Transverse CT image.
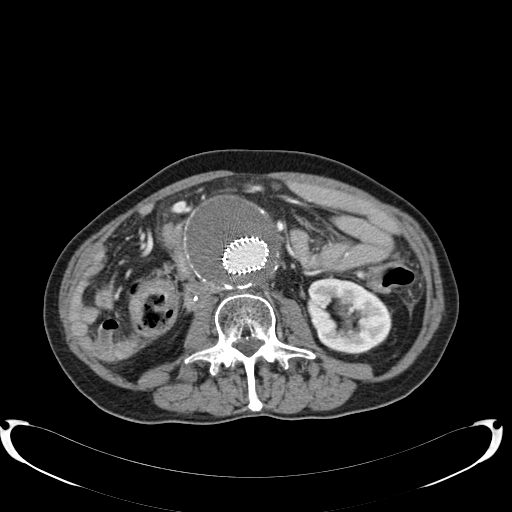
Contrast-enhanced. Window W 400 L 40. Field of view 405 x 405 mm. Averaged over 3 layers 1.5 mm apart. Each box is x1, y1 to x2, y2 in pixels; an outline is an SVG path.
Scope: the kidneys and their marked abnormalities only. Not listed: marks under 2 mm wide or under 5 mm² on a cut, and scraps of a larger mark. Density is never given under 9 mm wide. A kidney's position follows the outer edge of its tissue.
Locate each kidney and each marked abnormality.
There is no right kidney. Left kidney tissue: outline M330 278L358 284L365 290L373 293L384 303V305L387 307L389 315L391 316V330L389 331L386 340L383 341L381 344L375 346L374 348L365 351L364 353L358 354L344 353L343 351L334 350L322 343L319 338V335L317 334L314 323L312 322L310 312L308 311V302L311 300L309 288L312 283L320 281L321 279Z.
No focal abnormality is recorded in the left kidney on this cut.